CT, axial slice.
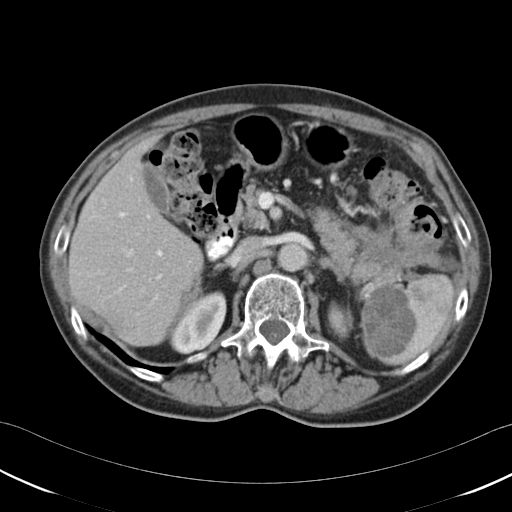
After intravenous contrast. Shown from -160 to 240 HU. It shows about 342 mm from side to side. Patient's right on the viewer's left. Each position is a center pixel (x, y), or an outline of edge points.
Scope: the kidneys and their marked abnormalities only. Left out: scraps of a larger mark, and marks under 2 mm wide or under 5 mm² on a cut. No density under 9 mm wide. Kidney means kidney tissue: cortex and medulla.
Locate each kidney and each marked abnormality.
Right kidney tissue: outline (213, 293) (219, 293) (226, 300) (226, 316) (223, 320) (222, 328) (217, 333) (216, 338) (207, 346) (203, 347) (202, 349) (194, 350) (192, 353) (178, 352) (175, 349) (174, 345) (172, 344) (172, 332) (174, 331) (175, 326) (178, 324) (181, 317) (195, 302) (197, 302) (199, 299) (204, 298) (205, 296) (212, 295), at the level of its upper pole. Left kidney tissue: outline (334, 309) (339, 310) (348, 320) (346, 330) (344, 332) (337, 331) (331, 323) (330, 315) (331, 312), cut through its upper pole.
No focal abnormality is marked in either kidney on this image.